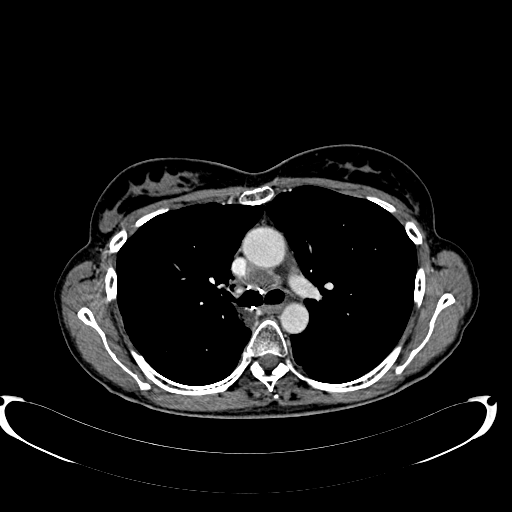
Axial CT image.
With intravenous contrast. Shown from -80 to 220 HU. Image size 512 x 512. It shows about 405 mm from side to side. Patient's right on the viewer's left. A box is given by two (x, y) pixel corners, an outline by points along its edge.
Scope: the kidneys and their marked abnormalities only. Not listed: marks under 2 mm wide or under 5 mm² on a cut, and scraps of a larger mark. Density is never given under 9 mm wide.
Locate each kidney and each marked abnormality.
The slice lies above the level of the kidney, by roughly 17 cm; no kidney tissue is cut.